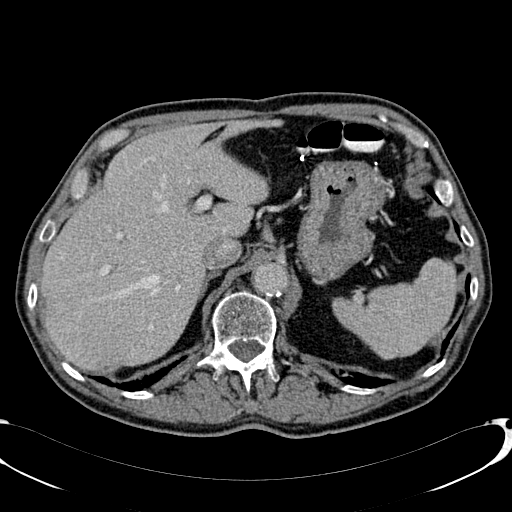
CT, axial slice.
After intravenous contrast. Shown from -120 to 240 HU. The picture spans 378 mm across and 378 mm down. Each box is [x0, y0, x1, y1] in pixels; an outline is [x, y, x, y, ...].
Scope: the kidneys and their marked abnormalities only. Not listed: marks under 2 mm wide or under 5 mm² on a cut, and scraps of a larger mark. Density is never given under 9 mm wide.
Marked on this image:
This slice is less than 3 cm above the level of the kidneys and shows no kidney.